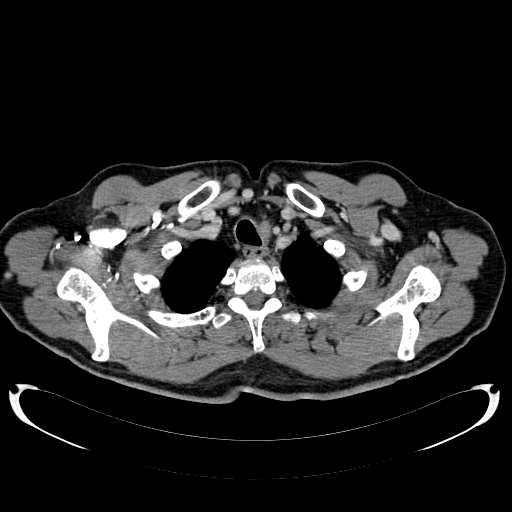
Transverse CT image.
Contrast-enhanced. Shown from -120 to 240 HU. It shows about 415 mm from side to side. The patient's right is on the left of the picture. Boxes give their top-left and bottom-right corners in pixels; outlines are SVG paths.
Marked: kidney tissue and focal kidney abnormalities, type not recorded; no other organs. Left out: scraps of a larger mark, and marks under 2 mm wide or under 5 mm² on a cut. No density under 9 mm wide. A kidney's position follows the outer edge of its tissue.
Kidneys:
The slice lies above the level of the kidneys, by roughly 23 cm; no kidney tissue is cut.